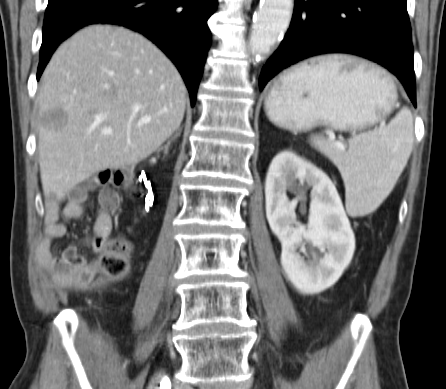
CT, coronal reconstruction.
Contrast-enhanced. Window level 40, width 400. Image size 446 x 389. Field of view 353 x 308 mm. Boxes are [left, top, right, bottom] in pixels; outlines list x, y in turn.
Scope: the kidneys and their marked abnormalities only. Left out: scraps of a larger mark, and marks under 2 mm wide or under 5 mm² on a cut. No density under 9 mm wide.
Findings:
There is no right kidney. Left kidney [263, 148, 357, 296].
No abnormality is recorded in the left kidney on this cut.